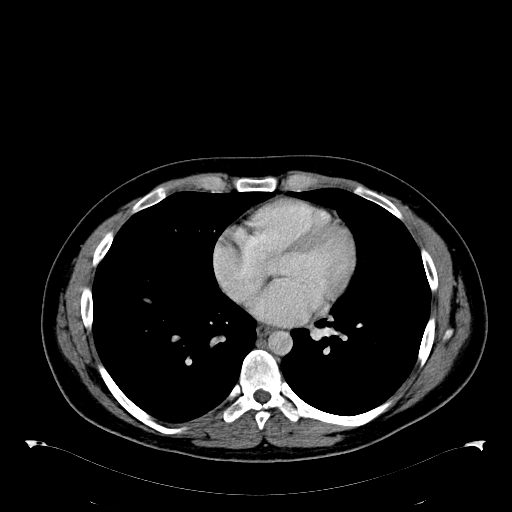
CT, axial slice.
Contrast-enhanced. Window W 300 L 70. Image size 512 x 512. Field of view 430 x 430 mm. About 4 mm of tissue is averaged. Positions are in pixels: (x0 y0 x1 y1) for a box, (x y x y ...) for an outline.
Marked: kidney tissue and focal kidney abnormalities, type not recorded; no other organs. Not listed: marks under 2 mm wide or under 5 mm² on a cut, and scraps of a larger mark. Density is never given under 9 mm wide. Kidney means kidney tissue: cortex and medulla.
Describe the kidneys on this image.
No kidney is on this slice, which lies roughly 11 cm above the level of the kidneys.